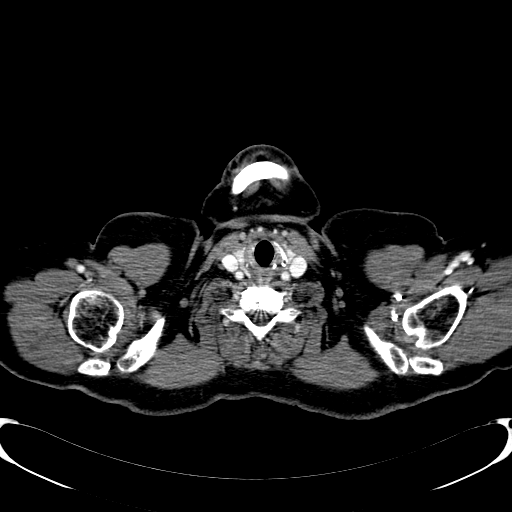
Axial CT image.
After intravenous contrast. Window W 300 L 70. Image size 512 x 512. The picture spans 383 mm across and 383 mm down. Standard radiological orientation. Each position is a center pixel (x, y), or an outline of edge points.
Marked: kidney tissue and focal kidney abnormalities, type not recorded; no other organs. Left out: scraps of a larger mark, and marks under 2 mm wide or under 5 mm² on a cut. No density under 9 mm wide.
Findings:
No kidney is on this slice, which lies about 28 cm above the level of the kidneys.